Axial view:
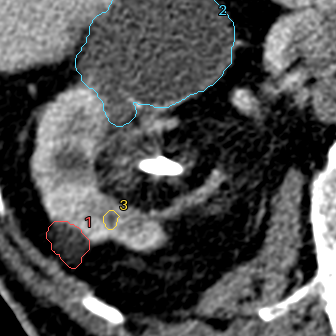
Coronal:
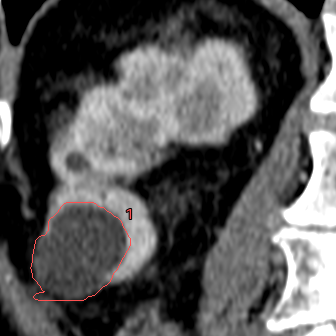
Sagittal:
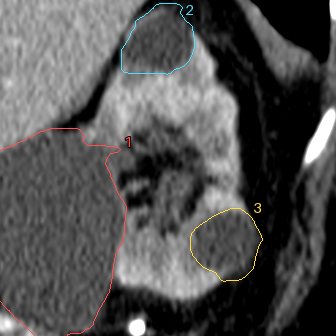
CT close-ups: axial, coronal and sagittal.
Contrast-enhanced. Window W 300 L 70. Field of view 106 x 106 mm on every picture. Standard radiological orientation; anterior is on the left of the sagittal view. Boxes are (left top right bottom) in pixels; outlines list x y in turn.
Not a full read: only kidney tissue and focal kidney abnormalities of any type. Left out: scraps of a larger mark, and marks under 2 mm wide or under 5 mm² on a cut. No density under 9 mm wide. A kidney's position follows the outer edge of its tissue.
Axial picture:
Right kidney tissue: in two parts, outline (80 80 99 93 99 96 105 103 105 110 110 120 118 126 110 138 110 149 106 150 99 157 95 167 96 180 99 188 112 201 139 215 147 215 153 218 167 229 167 239 156 250 150 253 138 253 124 247 119 242 97 242 89 239 79 229 56 220 50 214 45 198 36 181 31 178 31 156 37 146 37 123 40 112 44 116 59 98 71 92) and (128 97 184 127).
1. The right kidney has an abnormality of 1.5 x 1.1 cm, posterior part, average density -10 HU, darker than the nearby kidney tissue (about 120 HU).
2. Abnormality of the right kidney, partly outside the picture.
3. Abnormality of the right kidney, posterior part, 0.5 x 0.4 cm.
Marked but not outlined on the picture:
Right renal abnormality, at (54 145 93 171); only its edge is cut here.
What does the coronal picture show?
Right kidney tissue: outline (206 37 224 40 236 44 243 49 256 92 255 104 247 120 242 124 234 126 225 142 217 144 176 143 170 147 157 148 147 158 140 180 122 181 119 183 138 195 152 215 155 242 148 260 139 274 123 280 111 281 111 275 129 244 129 240 119 221 92 204 68 204 54 218 50 219 48 217 51 196 57 181 52 170 56 150 61 140 66 136 75 122 86 101 91 86 97 81 109 81 115 78 118 73 118 69 115 63 127 49 142 42 167 42 177 53 188 52 198 39).
1. 3.6 x 2.7 cm abnormality of the right kidney, lateral part.
Marked but not outlined on the picture:
Right renal abnormality, at (45 104 75 143); only its edge is cut here.
The right kidney has an abnormality of 0.9 x 0.7 cm, at (64 150 94 174).
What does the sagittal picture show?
Right kidney tissue: outline (193 32 199 35 213 52 218 64 215 70 217 78 226 83 229 93 237 102 235 112 238 117 242 137 241 198 247 211 245 213 240 211 230 211 214 218 196 231 193 235 192 246 195 255 204 265 217 271 221 277 217 285 191 303 172 304 144 290 131 289 125 286 113 290 109 288 113 255 122 240 125 207 114 189 104 161 110 152 118 149 114 148 90 148 85 146 81 141 83 136 80 130 82 125 92 119 98 112 101 101 106 93 109 78 117 61 123 62 123 69 126 71 169 72 175 67 181 66 190 56 193 47).
1. Right renal abnormality, cut off by the picture's edge.
2. 2.7 x 2.0 cm abnormality of the right kidney.
3. The right kidney has an abnormality of 2.3 x 2.1 cm, posterior part.
Marked but not outlined on the picture:
Abnormality of the right kidney, 1.2 x 0.7 cm, at (140 116 181 140).
Right renal abnormality, at (194 104 208 116); smaller than 5 mm in this plane.
Abnormality of the right kidney, at (211 145 229 154); under 5 mm on this cut.